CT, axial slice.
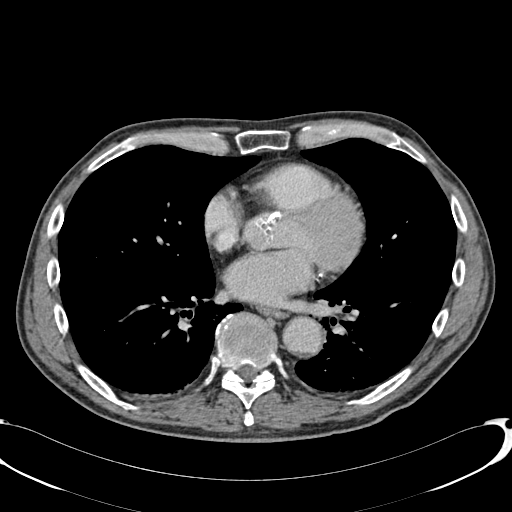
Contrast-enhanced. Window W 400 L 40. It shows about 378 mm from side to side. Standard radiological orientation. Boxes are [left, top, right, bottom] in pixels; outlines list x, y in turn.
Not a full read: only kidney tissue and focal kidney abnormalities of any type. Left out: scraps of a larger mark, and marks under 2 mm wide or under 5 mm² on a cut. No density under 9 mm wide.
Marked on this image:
No kidney is on this slice, which lies about 12 cm above the level of the kidneys.